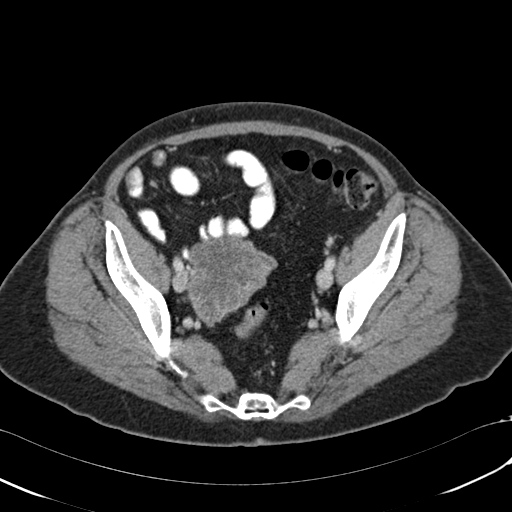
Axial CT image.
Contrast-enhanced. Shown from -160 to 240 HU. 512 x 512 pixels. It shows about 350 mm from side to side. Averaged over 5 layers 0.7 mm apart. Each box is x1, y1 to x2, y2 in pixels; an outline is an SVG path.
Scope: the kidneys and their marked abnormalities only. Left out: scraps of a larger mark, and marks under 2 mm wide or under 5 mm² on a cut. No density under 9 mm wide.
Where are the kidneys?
This slice is roughly 10 cm below the level of the kidneys and shows no kidney.
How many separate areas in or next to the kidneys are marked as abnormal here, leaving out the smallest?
None.